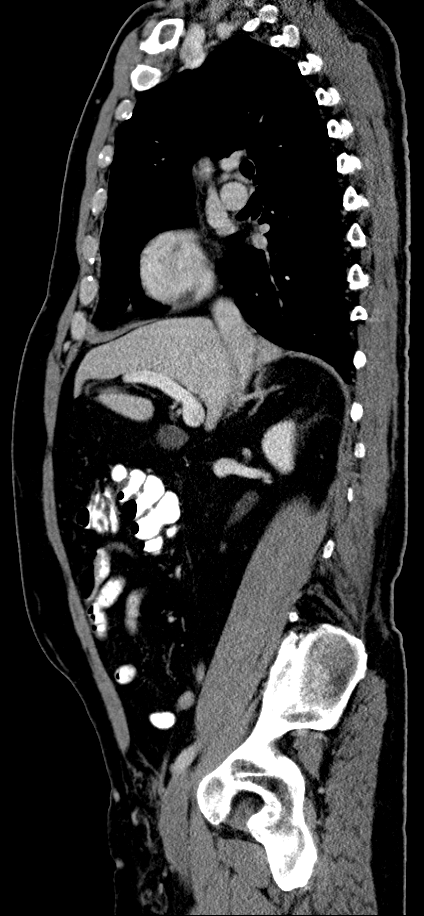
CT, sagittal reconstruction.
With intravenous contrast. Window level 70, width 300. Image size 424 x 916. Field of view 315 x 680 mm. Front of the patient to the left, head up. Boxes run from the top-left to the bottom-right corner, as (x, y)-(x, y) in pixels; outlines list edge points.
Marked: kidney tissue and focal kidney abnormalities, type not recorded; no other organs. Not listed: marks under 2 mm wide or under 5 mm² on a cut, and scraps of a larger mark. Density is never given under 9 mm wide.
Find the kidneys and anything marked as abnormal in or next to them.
Right kidney tissue: outline (283, 421) (293, 422) (296, 428) (292, 468) (288, 472) (280, 472) (273, 466) (265, 456) (262, 448) (262, 441) (268, 430) (274, 425).
No focal abnormality is marked in the right kidney on this image.